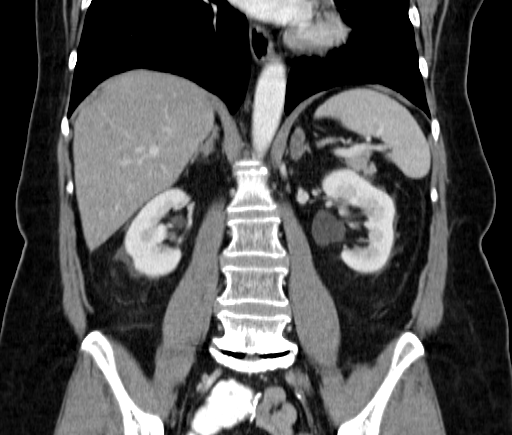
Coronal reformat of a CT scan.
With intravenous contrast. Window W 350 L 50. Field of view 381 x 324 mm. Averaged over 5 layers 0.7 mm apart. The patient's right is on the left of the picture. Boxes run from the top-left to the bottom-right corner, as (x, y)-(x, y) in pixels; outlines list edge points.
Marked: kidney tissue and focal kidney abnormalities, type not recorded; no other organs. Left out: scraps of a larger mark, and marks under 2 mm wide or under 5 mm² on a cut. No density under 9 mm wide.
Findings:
Right kidney tissue: outline (176, 187) (184, 192) (188, 201) (182, 208) (173, 208) (169, 211) (160, 220) (158, 227) (163, 232) (161, 246) (166, 249) (179, 249) (180, 257) (176, 267) (168, 274) (162, 276) (147, 275) (137, 267) (134, 258) (129, 254) (126, 248) (126, 236) (130, 224) (133, 222) (133, 220) (136, 218) (142, 208) (156, 196). Left kidney tissue: outline (341, 169) (355, 172) (375, 187) (386, 192) (395, 206) (395, 214) (392, 221) (394, 239) (392, 242) (390, 256) (384, 268) (380, 272) (377, 272) (375, 274) (364, 275) (355, 272) (345, 264) (342, 257) (344, 248) (365, 248) (368, 243) (369, 233) (365, 217) (360, 208) (355, 208) (341, 203) (324, 192) (324, 179) (332, 172).
No abnormality is recorded in either kidney on this cut.